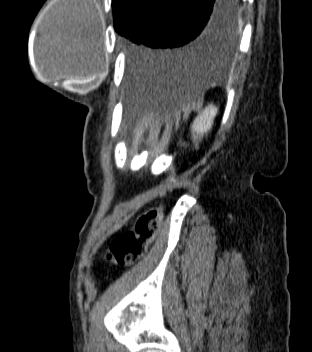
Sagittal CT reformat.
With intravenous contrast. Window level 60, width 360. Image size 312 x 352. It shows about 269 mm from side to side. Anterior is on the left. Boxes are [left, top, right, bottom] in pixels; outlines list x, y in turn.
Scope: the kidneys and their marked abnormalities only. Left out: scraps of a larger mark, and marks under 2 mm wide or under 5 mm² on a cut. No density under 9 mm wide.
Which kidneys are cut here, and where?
The left renal parenchyma is at [188, 101, 219, 147].
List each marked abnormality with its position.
The left kidney shows no marked focal lesion here.